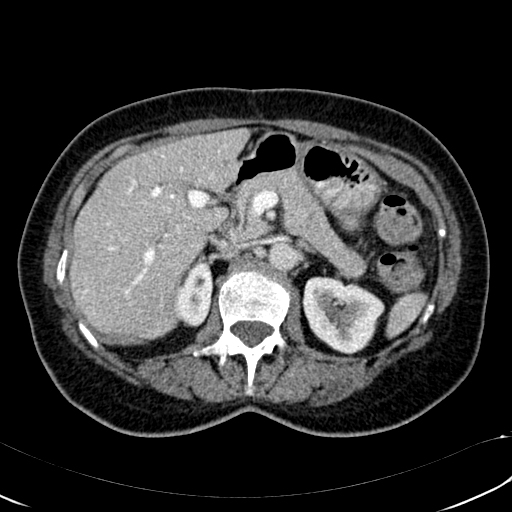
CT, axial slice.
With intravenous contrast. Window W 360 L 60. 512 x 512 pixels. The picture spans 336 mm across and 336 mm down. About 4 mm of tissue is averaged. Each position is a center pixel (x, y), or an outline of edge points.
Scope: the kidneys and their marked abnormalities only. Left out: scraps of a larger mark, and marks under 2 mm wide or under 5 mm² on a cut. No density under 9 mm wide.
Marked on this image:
Right kidney tissue: outline (199, 262) (205, 262) (209, 268) (210, 274) (212, 276) (212, 295) (209, 310) (205, 320) (199, 325) (191, 326) (182, 320) (179, 315) (176, 305) (176, 295) (178, 289) (185, 281) (190, 269), at the level of its upper pole. Left kidney tissue: outline (313, 278) (331, 278) (338, 280) (345, 287) (348, 285) (355, 285) (372, 293) (384, 304) (385, 311) (377, 318) (373, 335) (363, 349) (356, 352) (342, 353) (321, 339) (313, 331) (307, 320) (305, 310) (303, 308) (304, 290) (308, 280); the slice crosses its upper pole.
No focal abnormality is recorded in either kidney on this cut.